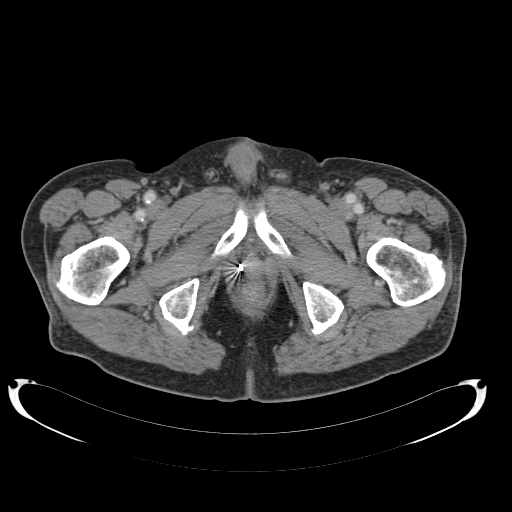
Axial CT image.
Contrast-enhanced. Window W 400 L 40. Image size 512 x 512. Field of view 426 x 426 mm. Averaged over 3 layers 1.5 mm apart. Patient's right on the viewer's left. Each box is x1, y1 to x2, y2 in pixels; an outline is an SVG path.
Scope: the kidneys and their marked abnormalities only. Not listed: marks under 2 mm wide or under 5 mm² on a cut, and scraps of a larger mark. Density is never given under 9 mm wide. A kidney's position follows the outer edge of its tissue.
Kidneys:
This slice is roughly 20 cm below the level of the kidneys and shows no kidney.